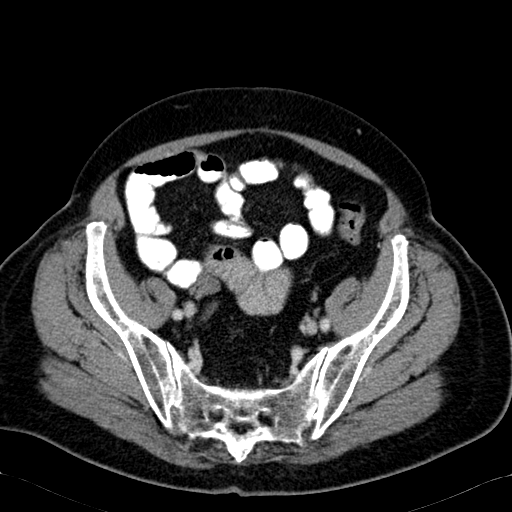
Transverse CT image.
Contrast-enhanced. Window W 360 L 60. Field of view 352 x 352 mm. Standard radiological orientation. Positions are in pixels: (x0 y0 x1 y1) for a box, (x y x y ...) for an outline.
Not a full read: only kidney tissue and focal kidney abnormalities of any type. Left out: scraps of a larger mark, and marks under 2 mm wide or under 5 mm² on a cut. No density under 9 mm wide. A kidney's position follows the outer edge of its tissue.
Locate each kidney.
This slice is about 9 cm below the level of the kidney and shows no kidney.
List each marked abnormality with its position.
None.